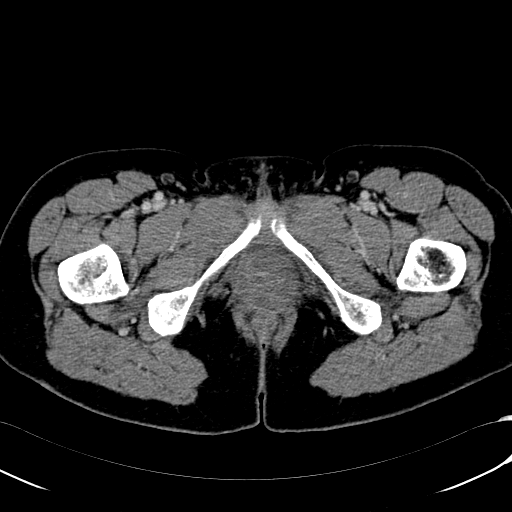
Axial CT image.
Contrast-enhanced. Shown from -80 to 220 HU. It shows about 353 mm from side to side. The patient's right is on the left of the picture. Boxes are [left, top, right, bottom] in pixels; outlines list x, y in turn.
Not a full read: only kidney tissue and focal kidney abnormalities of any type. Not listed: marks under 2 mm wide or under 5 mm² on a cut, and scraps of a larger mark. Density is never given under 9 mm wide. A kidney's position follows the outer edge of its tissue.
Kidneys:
The slice lies below the level of the kidneys, by roughly 21 cm; no kidney tissue is cut.